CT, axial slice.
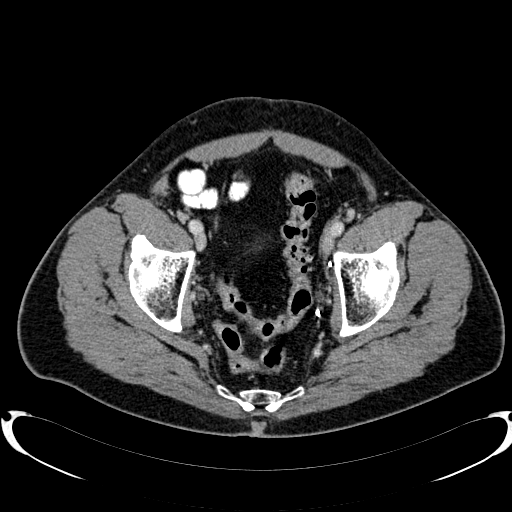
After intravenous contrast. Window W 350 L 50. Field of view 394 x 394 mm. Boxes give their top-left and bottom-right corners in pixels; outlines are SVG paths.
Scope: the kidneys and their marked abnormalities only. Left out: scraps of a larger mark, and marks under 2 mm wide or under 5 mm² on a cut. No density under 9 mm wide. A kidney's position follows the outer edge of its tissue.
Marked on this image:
The slice lies below the level of the kidneys, by roughly 14 cm; no kidney tissue is cut.